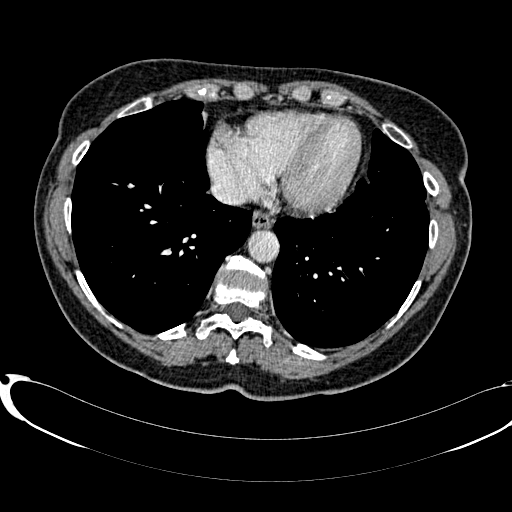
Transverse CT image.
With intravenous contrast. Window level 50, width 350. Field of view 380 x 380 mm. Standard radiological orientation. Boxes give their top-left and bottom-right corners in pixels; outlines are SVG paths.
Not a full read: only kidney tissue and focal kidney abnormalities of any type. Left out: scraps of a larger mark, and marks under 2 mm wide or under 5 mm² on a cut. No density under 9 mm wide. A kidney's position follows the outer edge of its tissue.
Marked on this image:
No kidney is on this slice, which lies about 9 cm above the level of the kidneys.